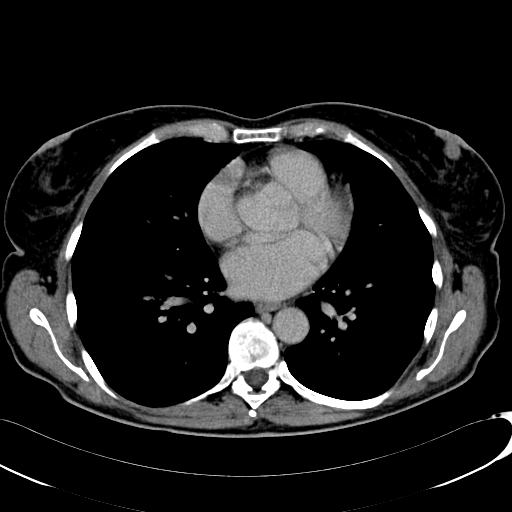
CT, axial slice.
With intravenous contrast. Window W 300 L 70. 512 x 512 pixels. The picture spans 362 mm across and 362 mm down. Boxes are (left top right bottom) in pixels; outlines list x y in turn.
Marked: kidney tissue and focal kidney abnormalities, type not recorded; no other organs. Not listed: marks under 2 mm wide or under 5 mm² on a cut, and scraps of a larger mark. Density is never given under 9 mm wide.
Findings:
This slice is about 8 cm above the level of the kidneys and shows no kidney.